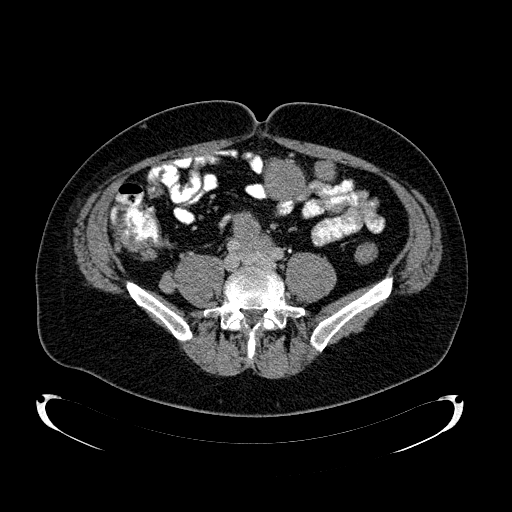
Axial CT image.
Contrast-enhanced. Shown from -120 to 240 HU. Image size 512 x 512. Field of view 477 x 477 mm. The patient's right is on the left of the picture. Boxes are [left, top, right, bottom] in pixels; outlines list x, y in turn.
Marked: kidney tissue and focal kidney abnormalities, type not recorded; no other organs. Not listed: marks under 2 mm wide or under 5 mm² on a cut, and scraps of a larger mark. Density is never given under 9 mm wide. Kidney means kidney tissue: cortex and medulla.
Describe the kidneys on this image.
No kidney is on this slice, which lies roughly 6 cm below the level of the kidneys.